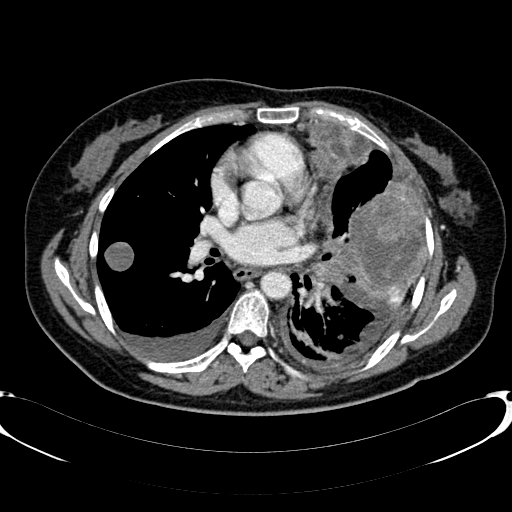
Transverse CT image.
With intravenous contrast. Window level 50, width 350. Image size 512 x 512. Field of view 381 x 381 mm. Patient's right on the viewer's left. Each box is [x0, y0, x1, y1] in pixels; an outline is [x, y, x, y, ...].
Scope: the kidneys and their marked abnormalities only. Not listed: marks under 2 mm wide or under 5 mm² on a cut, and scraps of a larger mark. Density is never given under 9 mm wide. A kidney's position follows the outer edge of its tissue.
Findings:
No kidney is on this slice, which lies roughly 10 cm above the level of the kidneys.